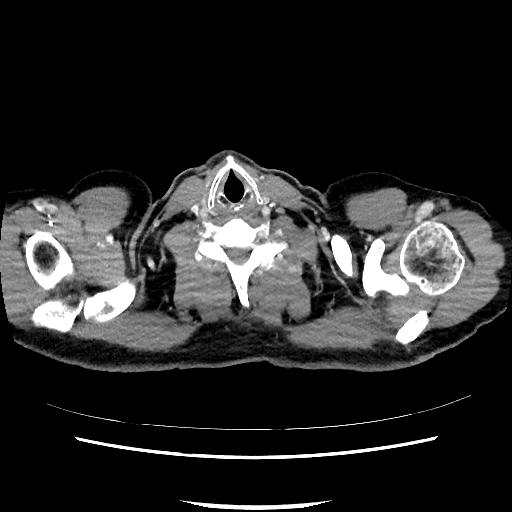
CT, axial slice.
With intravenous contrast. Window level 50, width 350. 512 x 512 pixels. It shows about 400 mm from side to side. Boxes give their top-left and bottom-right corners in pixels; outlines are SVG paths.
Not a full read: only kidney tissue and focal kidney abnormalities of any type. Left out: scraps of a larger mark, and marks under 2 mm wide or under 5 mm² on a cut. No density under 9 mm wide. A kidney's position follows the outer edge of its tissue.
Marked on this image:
No kidney is on this slice, which lies roughly 29 cm above the level of the kidneys.